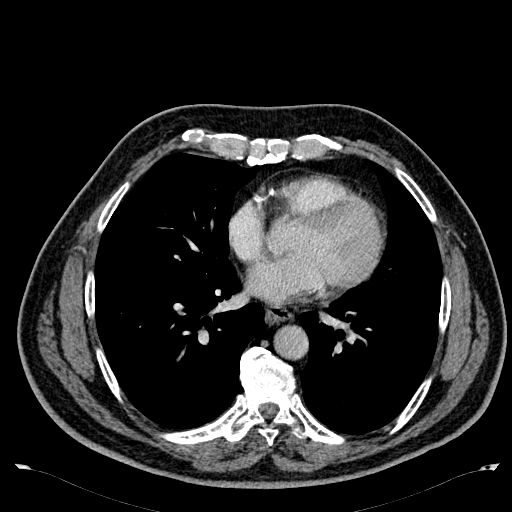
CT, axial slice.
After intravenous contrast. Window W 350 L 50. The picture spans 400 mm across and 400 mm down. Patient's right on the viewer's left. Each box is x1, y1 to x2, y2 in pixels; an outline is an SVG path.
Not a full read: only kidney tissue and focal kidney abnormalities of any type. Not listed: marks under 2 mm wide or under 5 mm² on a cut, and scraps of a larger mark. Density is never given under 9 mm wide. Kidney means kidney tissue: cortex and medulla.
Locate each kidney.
No kidney is on this slice, which lies about 10 cm above the level of the kidneys.
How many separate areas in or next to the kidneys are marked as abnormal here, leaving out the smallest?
None.